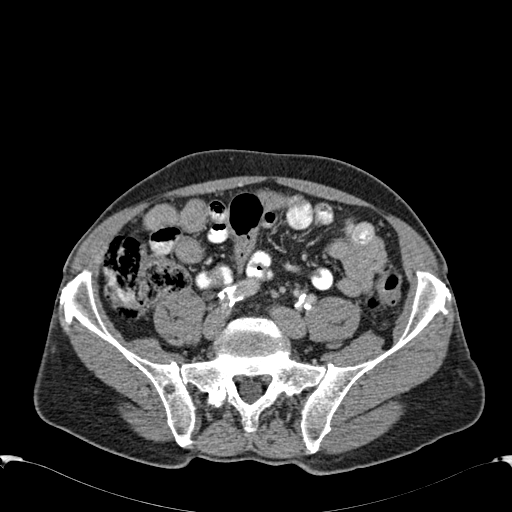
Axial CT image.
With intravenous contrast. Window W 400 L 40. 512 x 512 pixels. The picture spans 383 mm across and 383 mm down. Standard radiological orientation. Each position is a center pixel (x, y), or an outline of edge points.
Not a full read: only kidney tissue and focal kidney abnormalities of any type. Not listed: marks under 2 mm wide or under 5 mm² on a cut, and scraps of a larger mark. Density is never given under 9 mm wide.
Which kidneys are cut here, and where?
No kidney is on this slice, which lies roughly 6 cm below the level of the kidneys.
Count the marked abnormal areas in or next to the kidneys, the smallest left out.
None.